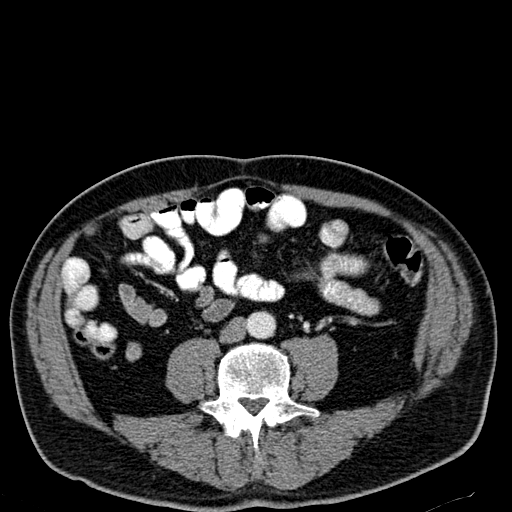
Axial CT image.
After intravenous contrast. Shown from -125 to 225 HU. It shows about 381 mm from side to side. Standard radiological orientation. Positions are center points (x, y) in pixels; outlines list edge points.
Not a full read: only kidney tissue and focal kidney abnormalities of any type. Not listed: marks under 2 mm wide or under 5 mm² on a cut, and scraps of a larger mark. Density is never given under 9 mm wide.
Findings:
This slice is roughly 4 cm below the level of the kidneys and shows no kidney.